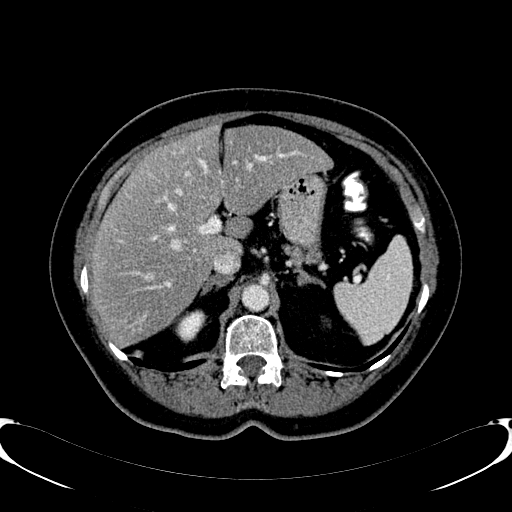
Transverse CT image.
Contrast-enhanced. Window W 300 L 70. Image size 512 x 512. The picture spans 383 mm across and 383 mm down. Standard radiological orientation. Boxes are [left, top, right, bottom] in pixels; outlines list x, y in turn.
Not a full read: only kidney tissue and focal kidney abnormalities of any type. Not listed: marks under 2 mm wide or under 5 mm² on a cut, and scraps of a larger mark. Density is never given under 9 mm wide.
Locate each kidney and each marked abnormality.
Right kidney tissue: [173, 308, 207, 345], at the level of its upper pole. This cut lies at the very end of the left kidney.
The right kidney shows no marked abnormality here.